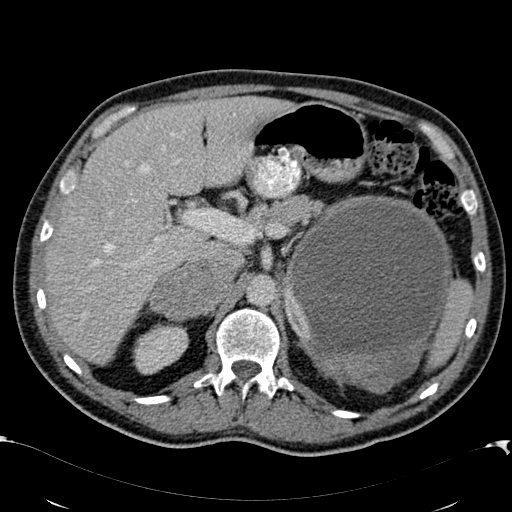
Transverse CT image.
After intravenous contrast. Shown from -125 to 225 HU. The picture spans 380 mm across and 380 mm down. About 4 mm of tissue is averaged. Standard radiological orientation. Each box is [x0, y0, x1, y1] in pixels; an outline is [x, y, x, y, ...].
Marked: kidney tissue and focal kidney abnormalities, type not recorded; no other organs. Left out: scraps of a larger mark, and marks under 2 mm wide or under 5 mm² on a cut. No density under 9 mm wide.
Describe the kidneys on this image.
The right renal parenchyma is at [133, 325, 190, 377], cut through its upper pole. Left kidney tissue: outline [286, 282, 289, 282, 289, 285, 293, 289, 302, 309, 302, 313, 308, 327, 309, 346, 317, 355, 333, 358, 374, 350, 390, 350, 414, 343, 420, 340, 431, 331, 412, 371, 393, 386, 390, 390, 388, 390, 387, 393, 375, 393, 370, 391, 369, 389, 359, 388, 329, 375, 311, 357, 291, 323, 288, 309, 286, 308].
Focal abnormality of the left kidney, 132 x 118 mm, outline [359, 198, 387, 198, 392, 200, 401, 200, 407, 205, 424, 214, 435, 224, 443, 236, 448, 252, 450, 268, 446, 288, 434, 326, 428, 334, 421, 340, 407, 346, 391, 350, 375, 350, 334, 358, 323, 357, 314, 354, 309, 347, 308, 328, 303, 317, 300, 305, 293, 290, 289, 286, 289, 268, 294, 259, 300, 240, 304, 233, 312, 226, 313, 223, 316, 222, 321, 216, 334, 207, 348, 201, 349, 199]; about 15 HU inside, near water density, hypodense to the adjacent parenchyma (50 HU).
The right kidney shows no marked focal abnormality here.